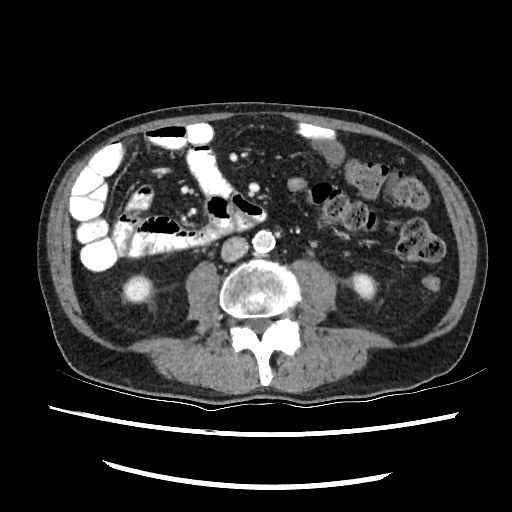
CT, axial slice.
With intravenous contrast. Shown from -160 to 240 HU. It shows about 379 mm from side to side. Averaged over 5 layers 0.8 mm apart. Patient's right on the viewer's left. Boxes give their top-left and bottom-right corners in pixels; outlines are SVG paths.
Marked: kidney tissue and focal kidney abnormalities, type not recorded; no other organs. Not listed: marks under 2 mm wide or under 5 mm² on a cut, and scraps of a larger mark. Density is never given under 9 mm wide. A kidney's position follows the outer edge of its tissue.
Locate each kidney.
Right kidney tissue: x1=124 y1=274 x2=153 y2=303, cut through its lower third. The left renal parenchyma is at x1=351 y1=272 x2=379 y2=301, at the level of its lower third.
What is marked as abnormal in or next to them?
No abnormality is recorded in either kidney on this cut.